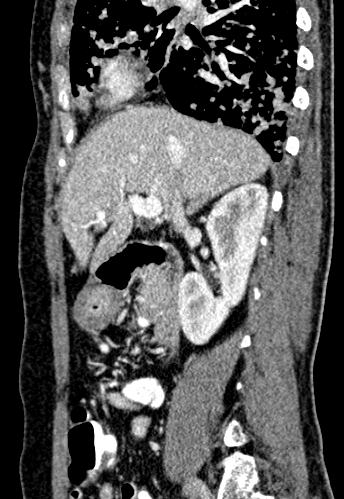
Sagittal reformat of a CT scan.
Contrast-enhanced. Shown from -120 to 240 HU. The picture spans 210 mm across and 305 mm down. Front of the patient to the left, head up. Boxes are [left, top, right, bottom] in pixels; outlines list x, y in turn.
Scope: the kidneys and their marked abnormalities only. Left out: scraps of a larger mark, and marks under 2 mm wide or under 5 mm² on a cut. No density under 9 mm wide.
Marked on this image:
Right kidney tissue: [176, 181, 271, 347].
No focal abnormality is recorded in the right kidney on this cut.